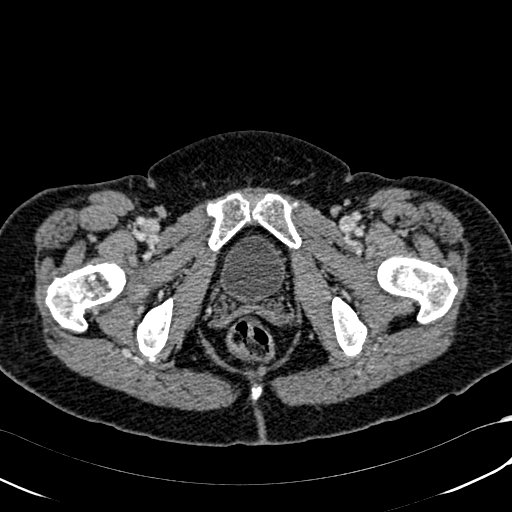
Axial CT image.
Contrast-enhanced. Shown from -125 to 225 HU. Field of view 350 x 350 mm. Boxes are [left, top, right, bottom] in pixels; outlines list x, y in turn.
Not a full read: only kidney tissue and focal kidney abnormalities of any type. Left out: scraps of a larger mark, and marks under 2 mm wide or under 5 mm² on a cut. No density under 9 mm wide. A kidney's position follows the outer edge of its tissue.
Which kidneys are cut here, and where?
This slice is about 18 cm below the level of the kidneys and shows no kidney.
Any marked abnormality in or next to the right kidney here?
No.
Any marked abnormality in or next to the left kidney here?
No.